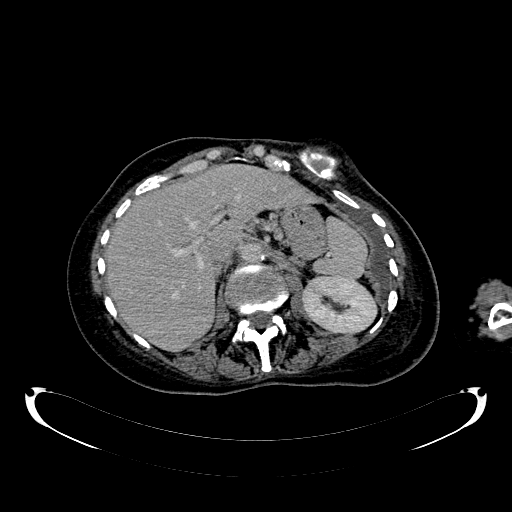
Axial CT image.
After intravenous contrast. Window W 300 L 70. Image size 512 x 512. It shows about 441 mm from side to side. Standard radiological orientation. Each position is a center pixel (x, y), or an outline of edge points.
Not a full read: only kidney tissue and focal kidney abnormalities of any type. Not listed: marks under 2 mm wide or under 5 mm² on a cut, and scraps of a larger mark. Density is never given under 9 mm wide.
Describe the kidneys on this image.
No right kidney on this image. Left kidney tissue: outline (336, 276) (352, 279) (363, 285) (374, 297) (378, 306) (378, 314) (372, 325) (363, 331) (357, 333) (337, 333) (317, 325) (306, 314) (303, 305) (303, 289) (314, 278).